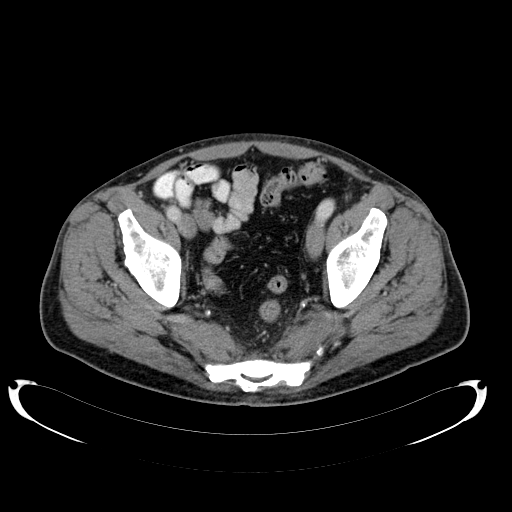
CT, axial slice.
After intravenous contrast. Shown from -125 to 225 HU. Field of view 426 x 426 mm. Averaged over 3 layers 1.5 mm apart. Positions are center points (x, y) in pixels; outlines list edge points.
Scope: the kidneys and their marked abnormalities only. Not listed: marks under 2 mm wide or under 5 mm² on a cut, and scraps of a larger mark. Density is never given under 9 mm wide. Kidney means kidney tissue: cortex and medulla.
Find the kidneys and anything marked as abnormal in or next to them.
The slice lies below the level of the kidneys, by roughly 12 cm; no kidney tissue is cut.